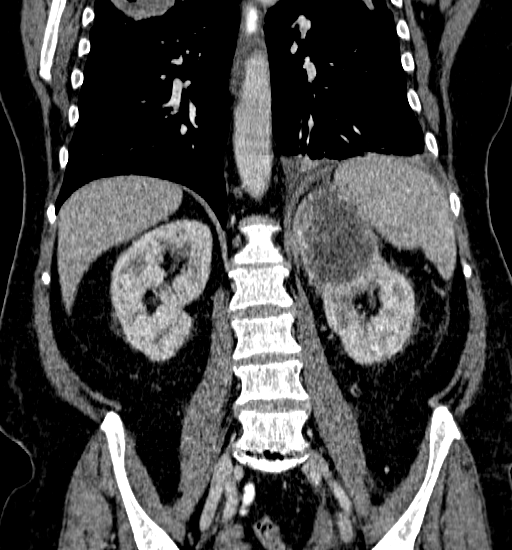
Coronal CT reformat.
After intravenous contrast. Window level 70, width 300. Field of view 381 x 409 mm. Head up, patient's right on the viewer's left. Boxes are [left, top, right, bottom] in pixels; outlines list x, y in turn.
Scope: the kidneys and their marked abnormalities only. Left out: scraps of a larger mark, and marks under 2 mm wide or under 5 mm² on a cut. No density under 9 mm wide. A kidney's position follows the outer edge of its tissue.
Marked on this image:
Right kidney tissue: outline [181, 218, 200, 220, 200, 222, 210, 230, 210, 276, 208, 278, 206, 288, 199, 296, 199, 298, 183, 308, 185, 313, 192, 320, 192, 329, 189, 334, 189, 337, 185, 340, 177, 353, 170, 359, 166, 361, 153, 361, 149, 359, 141, 351, 138, 351, 129, 342, 128, 338, 125, 335, 124, 328, 117, 319, 116, 312, 113, 307, 111, 295, 111, 278, 114, 266, 116, 265, 118, 258, 134, 240, 148, 232, 151, 232, 155, 228, 167, 224, 171, 220, 179, 220]. Left kidney tissue: outline [370, 260, 383, 260, 386, 262, 389, 268, 396, 272, 399, 272, 410, 282, 415, 298, 415, 318, 413, 328, 411, 330, 411, 335, 401, 351, 390, 359, 385, 359, 381, 363, 366, 364, 358, 363, 348, 355, 343, 347, 343, 344, 339, 336, 329, 326, 328, 319, 325, 314, 324, 303, 321, 298, 321, 292, 323, 286, 337, 286, 359, 274, 362, 274, 365, 271].
[{"finding": "mass next to the left kidney", "size": "77 x 57 mm", "density": "average density 35 HU, lower than the kidney tissue beside it (about 100 HU)", "notes": "more likely arising from the adrenal gland than from the kidney", "location": "outline [324, 183, 331, 183, 338, 189, 344, 190, 352, 198, 362, 212, 376, 240, 374, 247, 375, 251, 365, 272, 338, 286, 322, 284, 318, 282, 310, 274, 303, 249, 299, 240, 295, 219, 302, 202, 314, 189, 320, 187]"}]